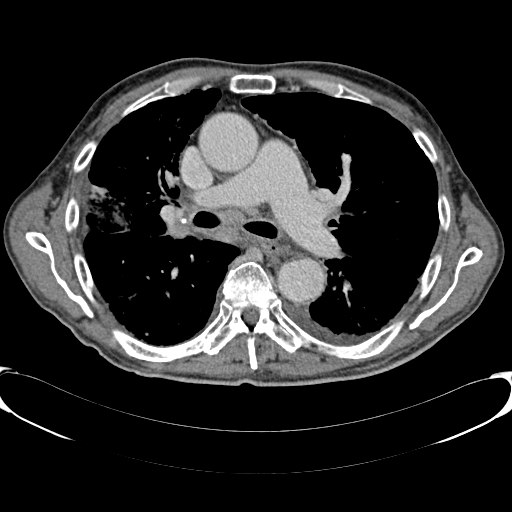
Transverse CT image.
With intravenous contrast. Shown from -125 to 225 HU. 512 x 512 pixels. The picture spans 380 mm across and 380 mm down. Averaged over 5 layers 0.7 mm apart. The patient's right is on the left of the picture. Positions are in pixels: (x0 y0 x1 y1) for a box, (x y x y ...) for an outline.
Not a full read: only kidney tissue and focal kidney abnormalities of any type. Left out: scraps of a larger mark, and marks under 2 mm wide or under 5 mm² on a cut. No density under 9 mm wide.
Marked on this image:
No kidney is on this slice, which lies about 15 cm above the level of the kidneys.